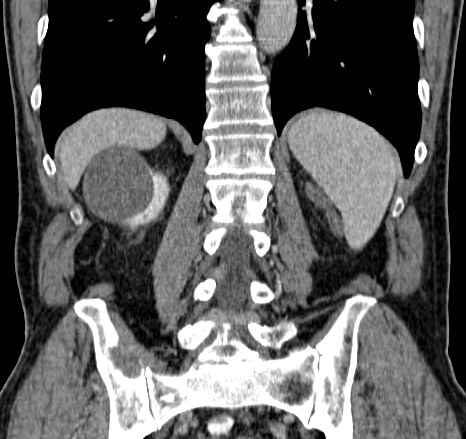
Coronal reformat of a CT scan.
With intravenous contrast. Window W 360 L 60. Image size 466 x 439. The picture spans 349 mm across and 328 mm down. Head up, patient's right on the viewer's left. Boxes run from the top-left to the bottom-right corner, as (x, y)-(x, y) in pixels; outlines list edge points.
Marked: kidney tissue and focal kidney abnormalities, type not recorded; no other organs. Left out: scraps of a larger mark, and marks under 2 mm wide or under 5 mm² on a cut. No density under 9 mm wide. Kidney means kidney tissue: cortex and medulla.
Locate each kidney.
Right kidney tissue: outline (151, 172) (162, 173) (162, 176) (159, 177) (164, 179) (166, 183) (167, 195) (164, 200) (162, 208) (156, 216) (156, 218) (142, 227) (139, 227) (135, 230) (131, 230) (130, 227) (119, 227) (115, 223) (125, 220) (127, 218) (130, 218) (132, 216) (135, 216) (149, 203) (153, 189) (153, 182). No left kidney on this image.
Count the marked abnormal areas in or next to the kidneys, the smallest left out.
One.
59 mm abnormality of the right kidney, lateral part, outline (115, 144) (119, 146) (135, 146) (139, 155) (150, 167) (153, 180) (153, 190) (150, 203) (136, 216) (119, 223) (107, 221) (96, 216) (87, 205) (83, 193) (85, 166) (101, 150) (109, 146) (113, 146); mean about 30 HU, hypodense to the adjacent parenchyma (145 HU).